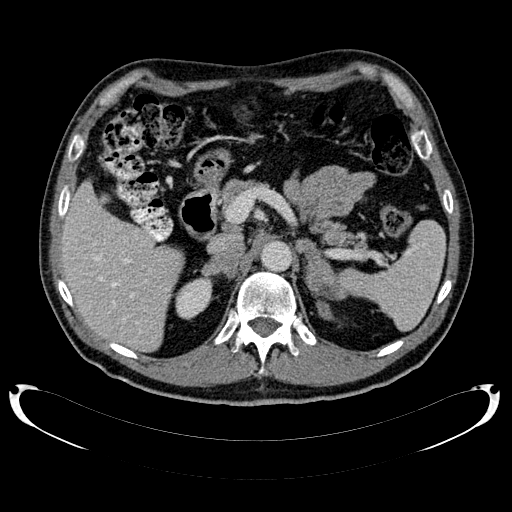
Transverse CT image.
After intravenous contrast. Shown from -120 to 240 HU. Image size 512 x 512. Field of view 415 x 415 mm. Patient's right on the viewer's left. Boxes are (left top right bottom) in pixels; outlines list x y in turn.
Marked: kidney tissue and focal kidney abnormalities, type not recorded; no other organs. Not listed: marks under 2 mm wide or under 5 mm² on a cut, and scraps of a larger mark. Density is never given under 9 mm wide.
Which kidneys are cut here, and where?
The right renal parenchyma is at (176 278 213 318), cut through its upper pole. This cut lies at the very end of the left kidney.
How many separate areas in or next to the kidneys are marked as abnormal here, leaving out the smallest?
None.
No focal abnormality is marked in the right kidney on this image.